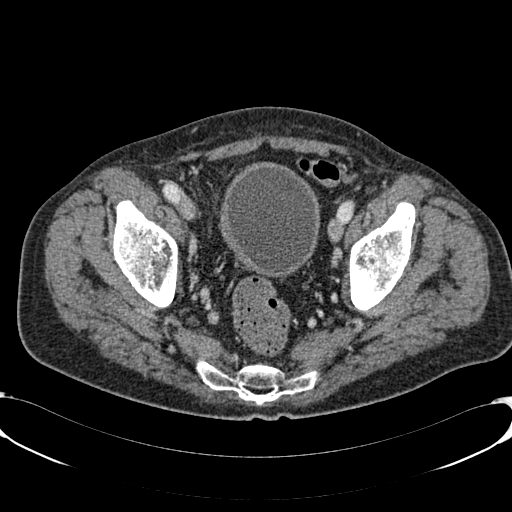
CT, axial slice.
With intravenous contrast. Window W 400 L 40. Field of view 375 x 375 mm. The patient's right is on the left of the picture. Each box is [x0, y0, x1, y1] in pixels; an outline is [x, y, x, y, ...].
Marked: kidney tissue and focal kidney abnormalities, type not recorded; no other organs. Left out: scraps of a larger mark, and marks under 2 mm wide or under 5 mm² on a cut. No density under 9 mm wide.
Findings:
The slice lies below the level of the kidneys, by about 14 cm; no kidney tissue is cut.